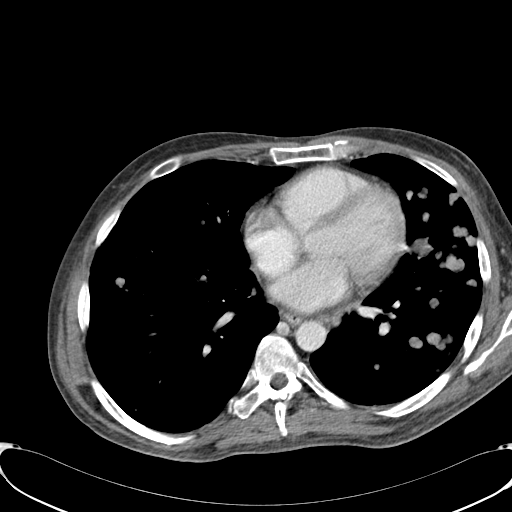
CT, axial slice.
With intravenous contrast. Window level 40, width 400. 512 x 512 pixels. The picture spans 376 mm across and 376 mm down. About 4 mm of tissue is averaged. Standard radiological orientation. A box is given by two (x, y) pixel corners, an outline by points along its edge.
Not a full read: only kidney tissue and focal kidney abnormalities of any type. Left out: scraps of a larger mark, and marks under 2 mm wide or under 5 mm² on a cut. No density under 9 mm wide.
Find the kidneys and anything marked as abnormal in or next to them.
The slice lies above the level of the kidneys, by roughly 12 cm; no kidney tissue is cut.